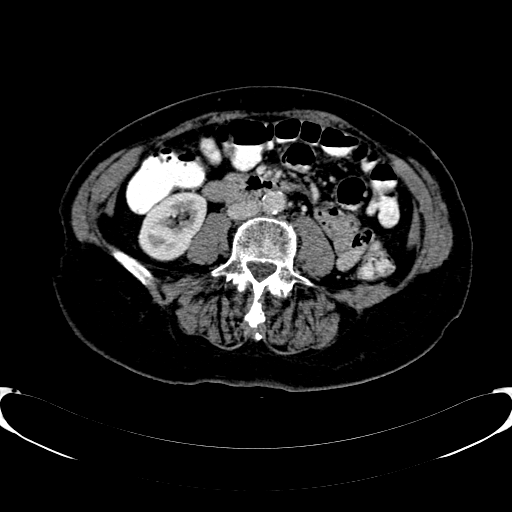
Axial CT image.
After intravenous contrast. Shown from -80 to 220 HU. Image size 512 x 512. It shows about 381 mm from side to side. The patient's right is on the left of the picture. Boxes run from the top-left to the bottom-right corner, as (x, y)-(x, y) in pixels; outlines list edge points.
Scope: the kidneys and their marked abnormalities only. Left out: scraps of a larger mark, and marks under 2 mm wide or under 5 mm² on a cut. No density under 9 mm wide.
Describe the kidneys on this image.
Right kidney tissue: outline (182, 192) (196, 193) (204, 200) (206, 204) (205, 219) (200, 226) (199, 230) (194, 234) (195, 234) (192, 241) (183, 252) (171, 260) (166, 261) (154, 259) (147, 255) (140, 245) (140, 229) (144, 223) (147, 214) (163, 201) (163, 199). No left kidney on this image.
The right kidney shows no marked focal abnormality here.